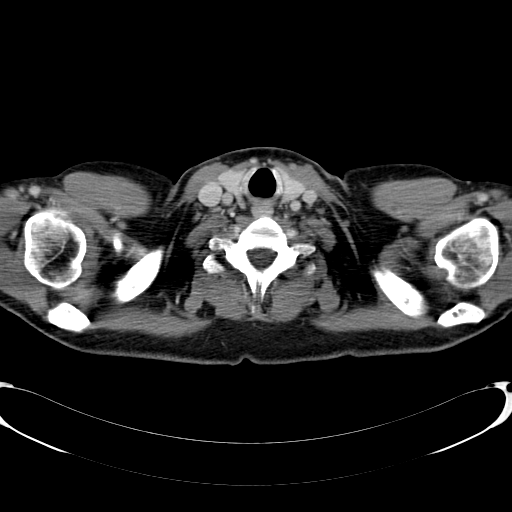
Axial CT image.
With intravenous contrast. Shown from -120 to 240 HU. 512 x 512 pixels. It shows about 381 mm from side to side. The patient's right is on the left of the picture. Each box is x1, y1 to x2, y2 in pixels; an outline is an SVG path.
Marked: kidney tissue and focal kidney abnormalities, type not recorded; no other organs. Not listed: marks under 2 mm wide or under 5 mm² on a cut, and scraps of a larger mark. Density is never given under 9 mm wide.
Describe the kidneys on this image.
The slice lies above the level of the kidneys, by roughly 26 cm; no kidney tissue is cut.